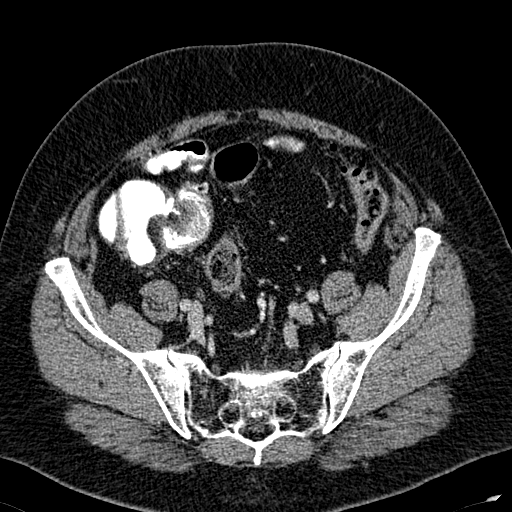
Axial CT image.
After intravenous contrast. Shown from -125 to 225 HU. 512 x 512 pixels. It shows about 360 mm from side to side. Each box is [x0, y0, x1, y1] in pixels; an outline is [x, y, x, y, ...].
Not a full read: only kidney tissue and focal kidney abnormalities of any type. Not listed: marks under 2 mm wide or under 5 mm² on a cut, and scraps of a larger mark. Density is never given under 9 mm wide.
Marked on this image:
No kidney is on this slice, which lies roughly 10 cm below the level of the kidneys.